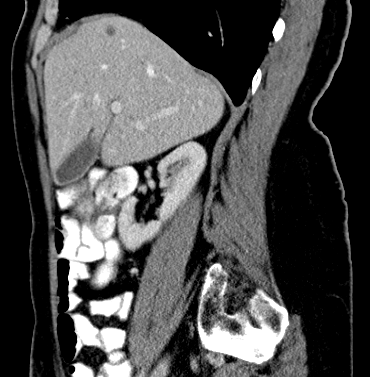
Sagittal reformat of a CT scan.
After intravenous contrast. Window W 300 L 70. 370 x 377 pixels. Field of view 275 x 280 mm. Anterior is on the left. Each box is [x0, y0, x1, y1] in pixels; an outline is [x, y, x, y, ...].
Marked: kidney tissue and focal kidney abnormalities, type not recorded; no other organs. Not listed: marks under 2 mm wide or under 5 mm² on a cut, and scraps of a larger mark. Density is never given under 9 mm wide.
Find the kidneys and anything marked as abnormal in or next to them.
Right kidney [117, 139, 209, 252].
The right kidney shows no marked abnormality here.